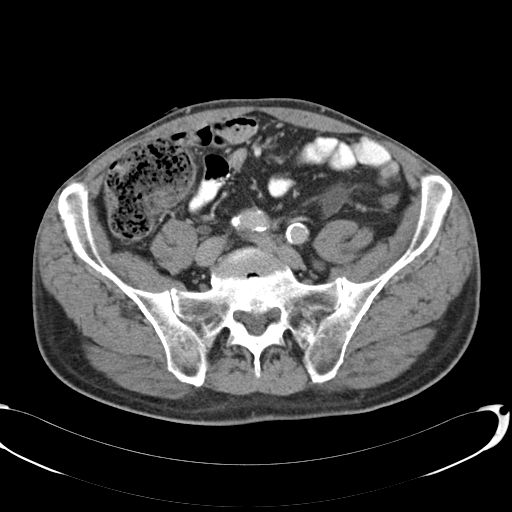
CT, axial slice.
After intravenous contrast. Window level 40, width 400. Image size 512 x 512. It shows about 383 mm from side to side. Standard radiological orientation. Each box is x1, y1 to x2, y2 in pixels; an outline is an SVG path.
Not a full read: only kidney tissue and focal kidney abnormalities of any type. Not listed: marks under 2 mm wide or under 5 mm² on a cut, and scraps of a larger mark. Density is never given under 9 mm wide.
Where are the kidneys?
The slice lies below the level of the kidneys, by less than 3 cm; no kidney tissue is cut.
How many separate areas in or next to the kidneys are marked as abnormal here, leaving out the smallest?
None.